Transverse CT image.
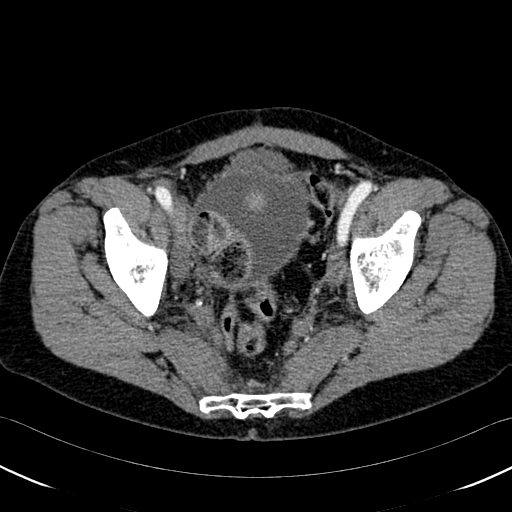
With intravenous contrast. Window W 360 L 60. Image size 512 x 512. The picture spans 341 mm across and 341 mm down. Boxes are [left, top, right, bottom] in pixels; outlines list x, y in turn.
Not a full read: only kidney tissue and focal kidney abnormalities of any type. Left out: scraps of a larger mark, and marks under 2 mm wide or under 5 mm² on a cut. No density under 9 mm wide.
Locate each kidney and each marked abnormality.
This slice is roughly 15 cm below the level of the kidneys and shows no kidney.